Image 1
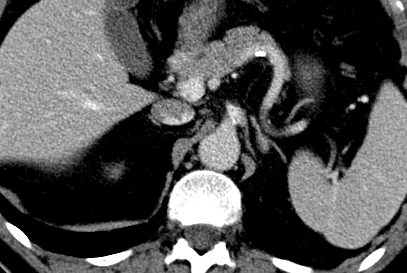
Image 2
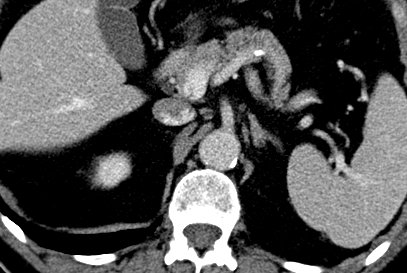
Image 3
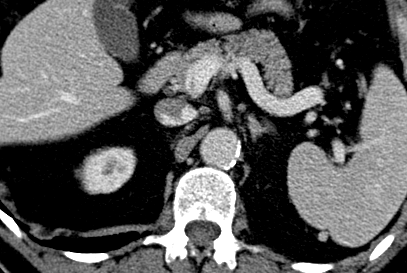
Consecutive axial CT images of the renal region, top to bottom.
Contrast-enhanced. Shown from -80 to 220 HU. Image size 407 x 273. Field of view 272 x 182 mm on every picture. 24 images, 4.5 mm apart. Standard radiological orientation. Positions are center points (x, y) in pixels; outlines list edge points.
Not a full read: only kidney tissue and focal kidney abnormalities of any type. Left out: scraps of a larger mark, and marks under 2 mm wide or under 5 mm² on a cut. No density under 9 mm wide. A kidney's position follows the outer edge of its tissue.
The right kidney comes into view on image 2. Image 2: right kidney center (111, 170). No lesion is marked on images 1 to 3.
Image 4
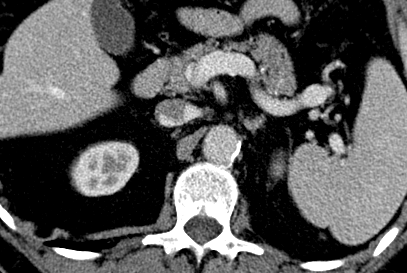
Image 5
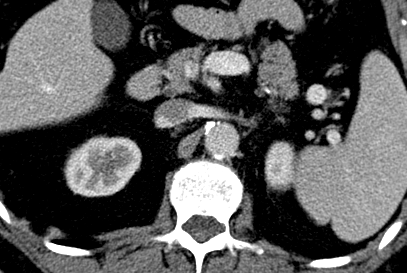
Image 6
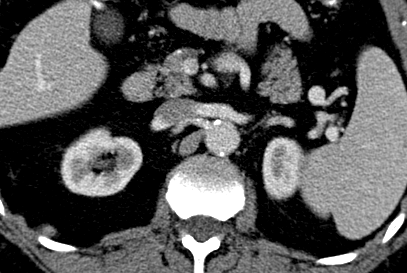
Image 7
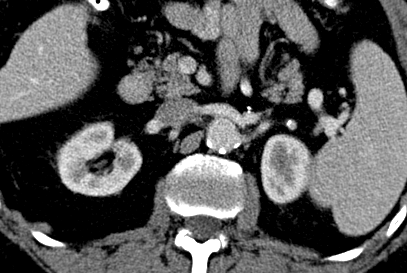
Left kidney: first seen on image 4. On image 7, right kidney center (100, 159) and left kidney center (285, 168). Images 4 to 7: no lesion recorded.
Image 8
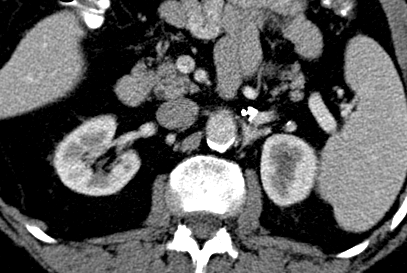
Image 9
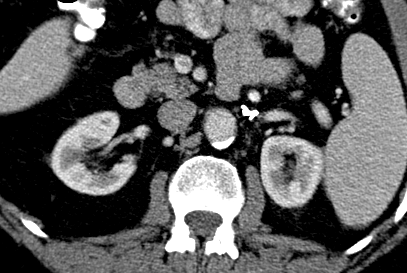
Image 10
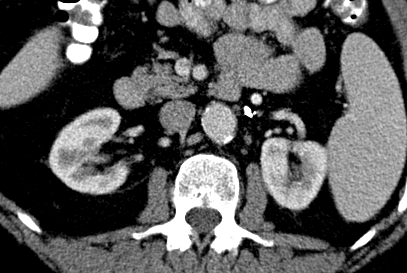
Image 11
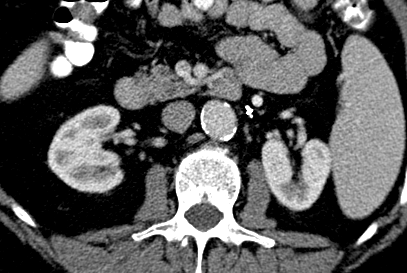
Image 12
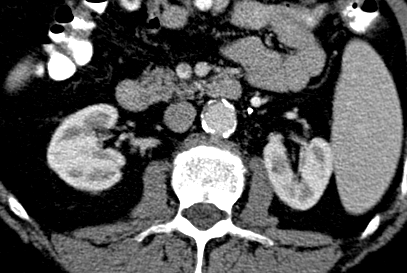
On image 8, right kidney center (96, 155) and left kidney center (288, 170). Images 8 to 12: no lesion recorded.
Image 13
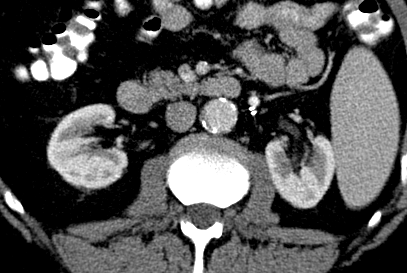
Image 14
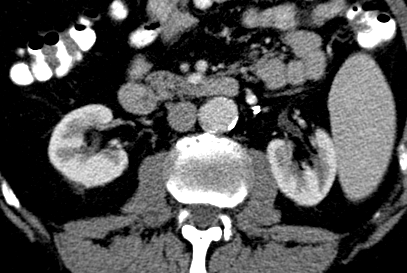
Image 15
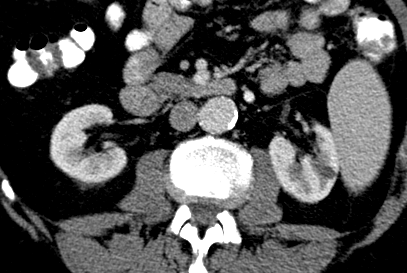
On image 14, right kidney center (88, 145) and left kidney center (301, 167). The left kidney shows a lesion that goes on past image 15.
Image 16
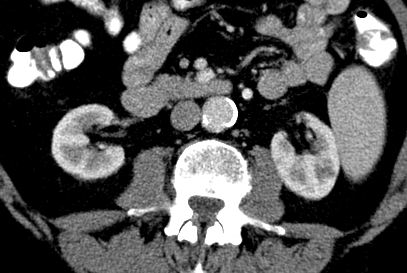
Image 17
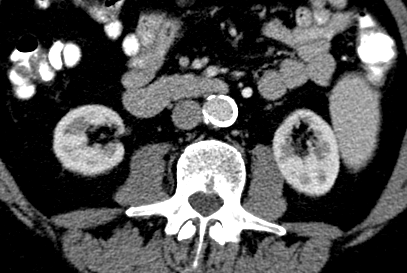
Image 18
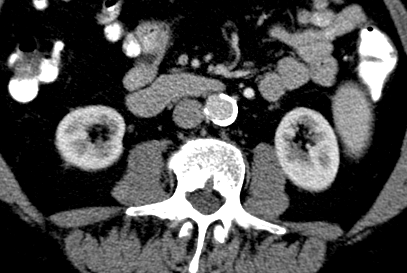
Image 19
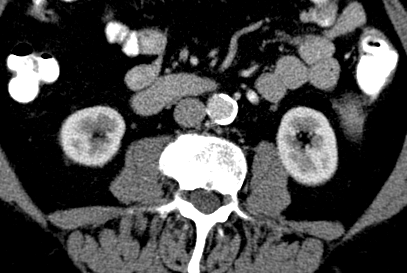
Image 19: right kidney center (93, 136) and left kidney center (307, 145). The left kidney has a lesion of 1.0 x 0.8 cm, lateral mid portion, on images 15 to 16, widest on image 15 at center (328, 172).
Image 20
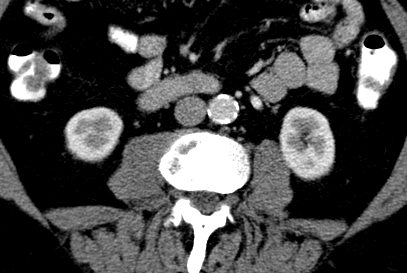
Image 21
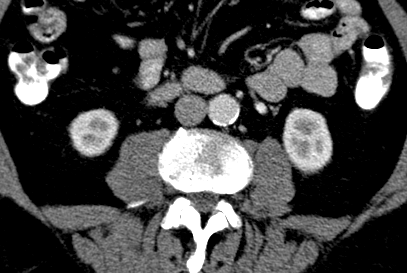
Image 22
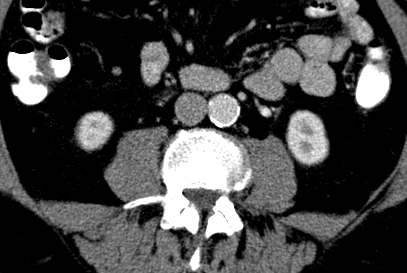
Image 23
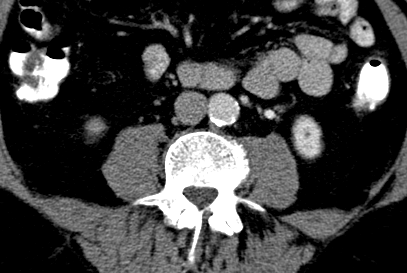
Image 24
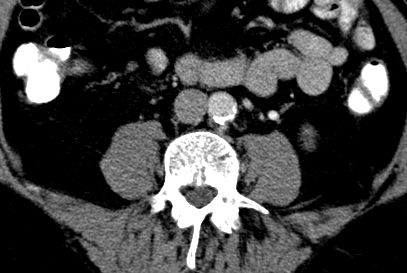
Image 21: right kidney center (94, 133) and left kidney center (307, 140). The right kidney ends on image 23. The left kidney ends on image 24.
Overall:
Right kidney: about 10.5 cm long, about 140 mL of kidney tissue, no marked lesions.
Left kidney: about 10 cm long, about 110 mL of kidney tissue, one marked lesion seen on these images.